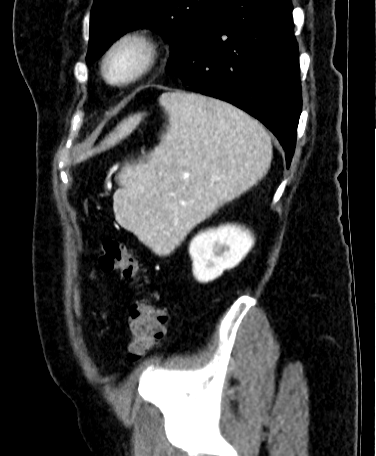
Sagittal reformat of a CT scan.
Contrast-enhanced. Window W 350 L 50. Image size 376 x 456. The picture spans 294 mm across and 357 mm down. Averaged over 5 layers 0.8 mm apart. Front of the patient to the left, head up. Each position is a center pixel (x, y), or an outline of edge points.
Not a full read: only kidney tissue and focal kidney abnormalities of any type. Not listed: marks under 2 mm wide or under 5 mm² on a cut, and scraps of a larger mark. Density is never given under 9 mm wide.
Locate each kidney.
Left kidney tissue: outline (226, 224) (234, 224) (238, 228) (247, 230) (254, 238) (253, 248) (248, 250) (249, 253) (237, 265) (225, 269) (219, 277) (209, 281) (200, 281) (194, 274) (194, 267) (190, 256) (191, 241) (196, 235) (201, 232) (211, 230) (216, 227) (221, 227).
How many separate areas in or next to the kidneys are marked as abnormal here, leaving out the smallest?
None.
No focal lesion is recorded in the left kidney on this cut.